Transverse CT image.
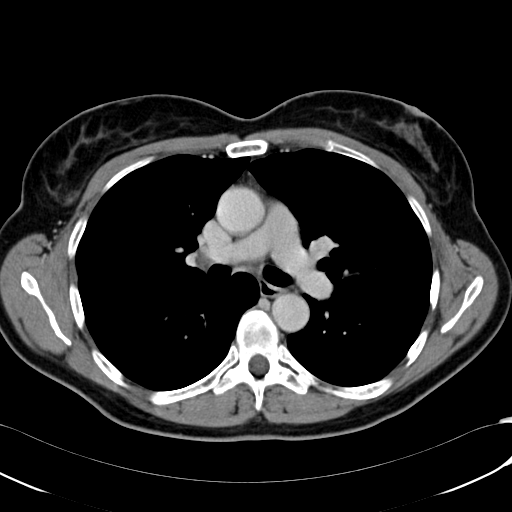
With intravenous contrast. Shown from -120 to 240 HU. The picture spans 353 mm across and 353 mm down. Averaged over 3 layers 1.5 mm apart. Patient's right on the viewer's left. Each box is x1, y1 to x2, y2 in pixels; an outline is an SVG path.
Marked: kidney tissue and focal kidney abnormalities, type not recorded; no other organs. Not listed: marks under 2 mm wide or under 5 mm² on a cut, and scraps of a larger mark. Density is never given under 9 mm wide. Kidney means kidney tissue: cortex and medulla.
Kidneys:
No kidney is on this slice, which lies about 15 cm above the level of the kidneys.